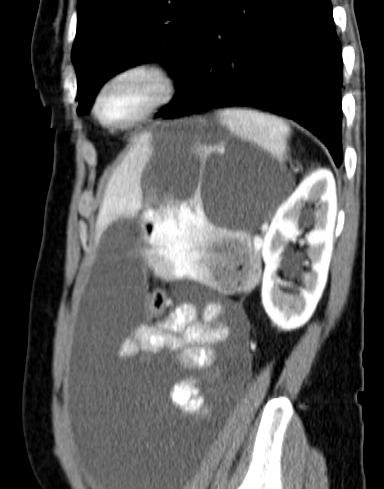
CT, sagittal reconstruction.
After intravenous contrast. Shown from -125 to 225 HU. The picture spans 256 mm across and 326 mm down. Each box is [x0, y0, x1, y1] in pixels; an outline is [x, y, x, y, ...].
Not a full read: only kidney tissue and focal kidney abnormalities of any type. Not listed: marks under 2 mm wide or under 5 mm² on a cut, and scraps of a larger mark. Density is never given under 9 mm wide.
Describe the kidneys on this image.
The left renal parenchyma is at [259, 167, 339, 333].
No focal abnormality is marked in the left kidney on this image.